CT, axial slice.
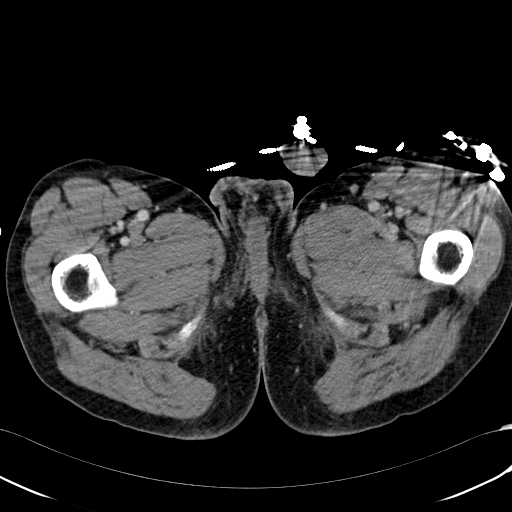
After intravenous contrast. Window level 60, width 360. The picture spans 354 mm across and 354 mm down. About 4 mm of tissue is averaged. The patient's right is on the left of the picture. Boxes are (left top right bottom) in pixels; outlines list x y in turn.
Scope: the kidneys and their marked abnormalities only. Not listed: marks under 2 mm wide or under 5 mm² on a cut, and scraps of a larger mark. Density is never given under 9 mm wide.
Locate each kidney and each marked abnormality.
The slice lies below the level of the kidneys, by about 24 cm; no kidney tissue is cut.